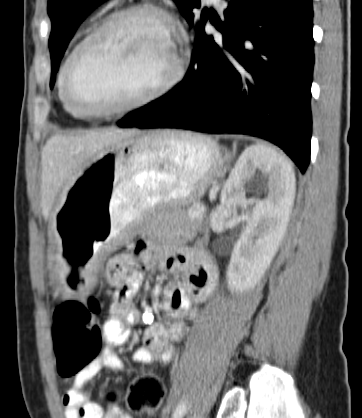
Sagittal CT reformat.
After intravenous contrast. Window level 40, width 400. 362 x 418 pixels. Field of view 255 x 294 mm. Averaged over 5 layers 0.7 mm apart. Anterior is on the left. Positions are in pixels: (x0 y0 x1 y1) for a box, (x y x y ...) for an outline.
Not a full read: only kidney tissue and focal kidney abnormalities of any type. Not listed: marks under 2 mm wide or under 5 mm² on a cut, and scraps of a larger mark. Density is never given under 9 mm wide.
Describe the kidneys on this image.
Left kidney tissue: outline (253 143 265 143 273 147 280 154 289 160 294 170 296 189 286 233 276 253 271 259 258 282 251 289 245 292 236 292 229 288 227 269 234 247 244 227 244 220 238 208 226 207 221 203 221 194 224 183 231 173 236 162 244 151).